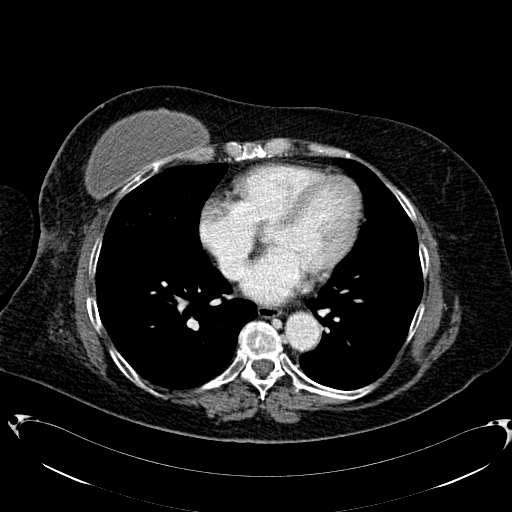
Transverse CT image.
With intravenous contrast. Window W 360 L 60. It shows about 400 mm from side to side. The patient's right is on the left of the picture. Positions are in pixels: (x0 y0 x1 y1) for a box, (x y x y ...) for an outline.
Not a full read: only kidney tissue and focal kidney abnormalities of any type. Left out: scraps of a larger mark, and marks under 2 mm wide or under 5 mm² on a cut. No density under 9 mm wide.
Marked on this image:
This slice is roughly 10 cm above the level of the kidneys and shows no kidney.